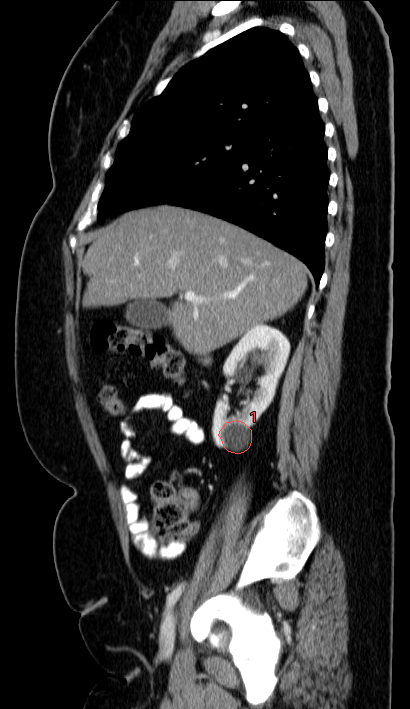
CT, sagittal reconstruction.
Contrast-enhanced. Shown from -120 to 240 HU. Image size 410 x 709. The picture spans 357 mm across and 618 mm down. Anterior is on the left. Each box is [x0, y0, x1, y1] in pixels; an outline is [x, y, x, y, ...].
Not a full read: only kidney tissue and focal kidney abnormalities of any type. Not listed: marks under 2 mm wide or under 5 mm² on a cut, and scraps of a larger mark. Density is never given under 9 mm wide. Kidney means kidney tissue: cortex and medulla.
Right kidney tissue: outline [258, 325, 270, 326, 272, 328, 278, 329, 290, 342, 290, 353, 270, 405, 250, 428, 243, 424, 236, 422, 227, 424, 220, 435, 224, 441, 223, 447, 216, 442, 213, 434, 213, 420, 215, 416, 217, 403, 221, 400, 225, 401, 228, 408, 228, 413, 230, 415, 234, 415, 237, 411, 241, 410, 244, 405, 243, 402, 249, 400, 254, 395, 259, 385, 258, 381, 264, 374, 265, 370, 263, 365, 263, 353, 259, 349, 250, 353, 247, 361, 240, 365, 232, 374, 225, 374, 224, 366, 227, 358, 237, 343, 244, 335].
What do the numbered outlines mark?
1. Lesion of the right kidney, lower pole, 28 mm, mean about 10 HU, hypodense to the adjacent parenchyma (130 HU).